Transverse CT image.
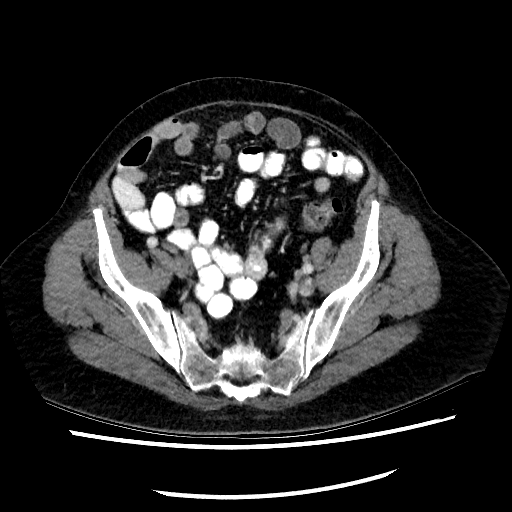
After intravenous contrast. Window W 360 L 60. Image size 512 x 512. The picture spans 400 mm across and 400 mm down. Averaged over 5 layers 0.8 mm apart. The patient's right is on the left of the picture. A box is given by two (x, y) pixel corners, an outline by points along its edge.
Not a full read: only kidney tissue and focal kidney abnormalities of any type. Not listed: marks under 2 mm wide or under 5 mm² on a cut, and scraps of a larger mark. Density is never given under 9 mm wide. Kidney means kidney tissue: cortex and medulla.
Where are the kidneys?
This slice is roughly 7 cm below the level of the kidneys and shows no kidney.
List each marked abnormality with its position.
None.